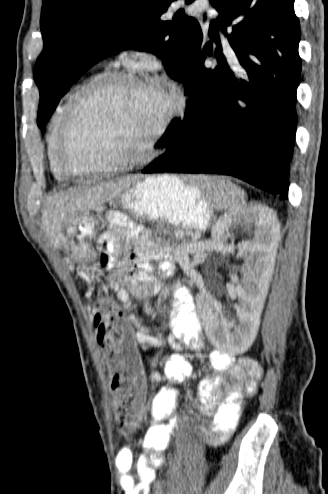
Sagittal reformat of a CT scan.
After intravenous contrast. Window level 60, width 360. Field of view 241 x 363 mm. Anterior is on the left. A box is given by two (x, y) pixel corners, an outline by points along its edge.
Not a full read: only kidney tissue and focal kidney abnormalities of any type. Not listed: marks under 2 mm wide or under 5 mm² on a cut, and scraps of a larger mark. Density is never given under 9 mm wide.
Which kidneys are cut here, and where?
The left renal parenchyma is at (194, 202)-(282, 358).
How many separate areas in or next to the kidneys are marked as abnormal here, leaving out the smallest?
None.
No focal abnormality is recorded in the left kidney on this cut.